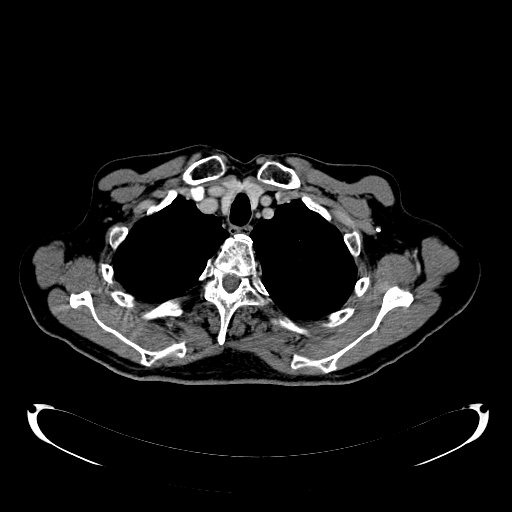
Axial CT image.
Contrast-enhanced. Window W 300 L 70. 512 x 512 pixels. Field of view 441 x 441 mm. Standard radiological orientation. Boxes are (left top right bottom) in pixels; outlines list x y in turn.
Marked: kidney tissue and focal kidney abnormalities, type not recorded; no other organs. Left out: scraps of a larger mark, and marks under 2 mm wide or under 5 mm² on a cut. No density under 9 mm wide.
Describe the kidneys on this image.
No kidney is on this slice, which lies roughly 23 cm above the level of the kidneys.